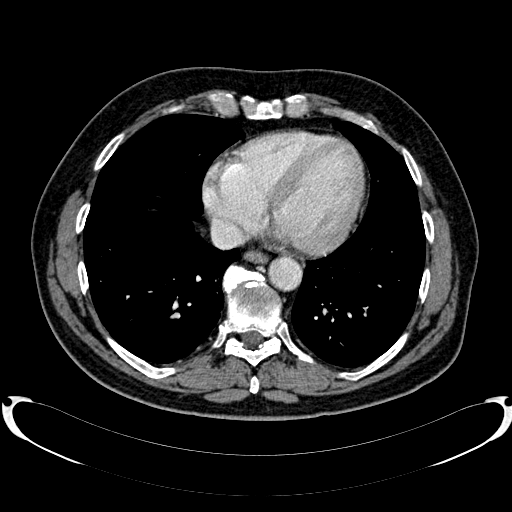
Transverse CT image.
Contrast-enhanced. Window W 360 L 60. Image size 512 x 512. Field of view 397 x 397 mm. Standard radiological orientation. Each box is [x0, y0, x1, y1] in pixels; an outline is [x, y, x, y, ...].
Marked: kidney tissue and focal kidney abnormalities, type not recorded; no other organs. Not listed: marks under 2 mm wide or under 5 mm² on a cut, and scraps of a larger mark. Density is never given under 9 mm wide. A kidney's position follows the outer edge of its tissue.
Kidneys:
This slice is about 9 cm above the level of the kidneys and shows no kidney.